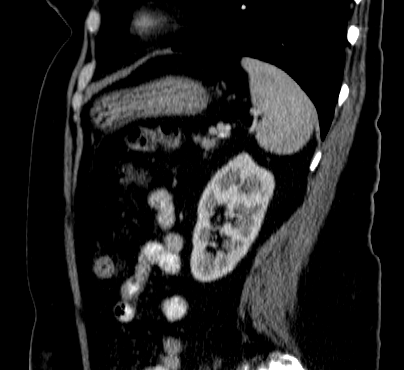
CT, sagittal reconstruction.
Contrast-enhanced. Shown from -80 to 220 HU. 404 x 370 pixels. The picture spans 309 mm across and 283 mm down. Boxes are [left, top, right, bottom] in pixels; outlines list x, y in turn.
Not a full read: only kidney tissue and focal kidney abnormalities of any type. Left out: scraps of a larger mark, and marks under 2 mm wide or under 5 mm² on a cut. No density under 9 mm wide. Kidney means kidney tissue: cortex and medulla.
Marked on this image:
Left kidney tissue: [188, 150, 277, 284].
No focal lesion is recorded in the left kidney on this cut.